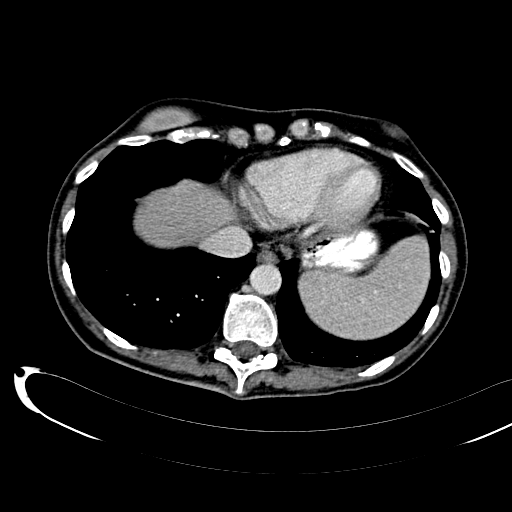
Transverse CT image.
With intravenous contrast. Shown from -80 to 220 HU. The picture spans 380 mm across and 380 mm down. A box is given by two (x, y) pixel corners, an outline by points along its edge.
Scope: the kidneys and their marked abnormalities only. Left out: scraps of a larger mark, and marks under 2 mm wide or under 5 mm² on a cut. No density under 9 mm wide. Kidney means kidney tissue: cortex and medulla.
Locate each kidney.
No kidney is on this slice, which lies less than 3 cm above the level of the kidneys.
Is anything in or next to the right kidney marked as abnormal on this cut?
No.
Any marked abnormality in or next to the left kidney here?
No.